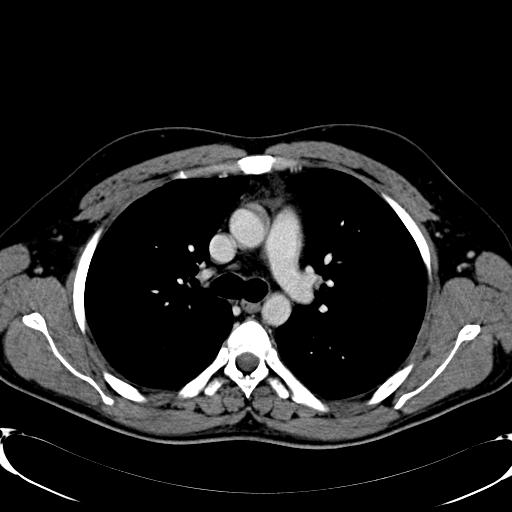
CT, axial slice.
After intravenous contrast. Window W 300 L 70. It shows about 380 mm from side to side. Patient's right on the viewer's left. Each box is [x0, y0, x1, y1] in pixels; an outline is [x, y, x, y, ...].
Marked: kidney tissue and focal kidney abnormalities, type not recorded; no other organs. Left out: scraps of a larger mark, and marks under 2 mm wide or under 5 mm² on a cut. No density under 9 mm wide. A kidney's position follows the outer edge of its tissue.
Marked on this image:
No kidney is on this slice, which lies about 16 cm above the level of the kidneys.